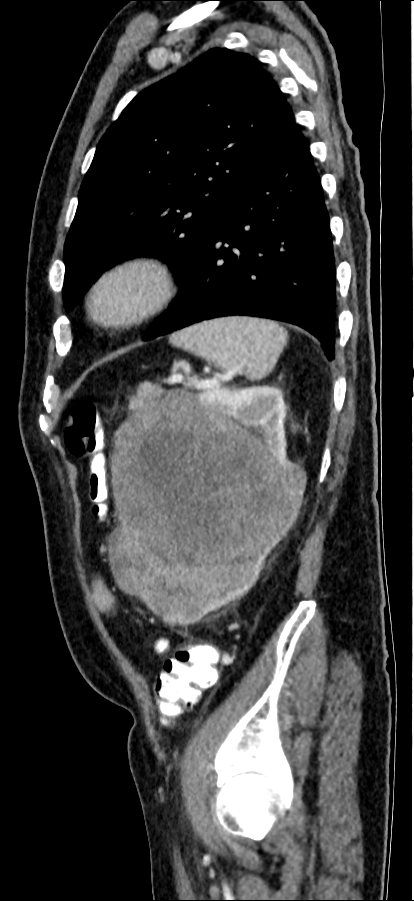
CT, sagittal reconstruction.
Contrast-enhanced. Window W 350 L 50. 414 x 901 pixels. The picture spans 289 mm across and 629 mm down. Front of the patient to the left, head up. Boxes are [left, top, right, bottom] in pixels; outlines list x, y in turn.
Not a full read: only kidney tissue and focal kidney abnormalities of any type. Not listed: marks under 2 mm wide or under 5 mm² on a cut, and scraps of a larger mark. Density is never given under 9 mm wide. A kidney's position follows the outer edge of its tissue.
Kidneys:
Left kidney tissue: outline [262, 385, 278, 387, 283, 392, 283, 398, 286, 402, 287, 409, 285, 427, 286, 452, 289, 462, 288, 463, 283, 463, 277, 457, 276, 454, 272, 452, 267, 443, 263, 442, 261, 439, 256, 438, 252, 433, 244, 428, 240, 422, 236, 422, 236, 419, 233, 417, 232, 414, 222, 412, 214, 408, 208, 408, 208, 405, 201, 403, 198, 397, 198, 392, 212, 391, 225, 387, 233, 389, 245, 389].
164 x 140 mm abnormality of the left kidney, outline [173, 389, 182, 389, 187, 392, 196, 392, 198, 393, 200, 401, 202, 403, 208, 404, 209, 408, 215, 408, 217, 410, 233, 414, 236, 420, 238, 422, 241, 422, 244, 427, 254, 433, 259, 439, 262, 439, 264, 442, 268, 443, 272, 451, 276, 453, 284, 463, 291, 463, 299, 467, 306, 475, 306, 489, 304, 493, 304, 498, 300, 511, 294, 521, 294, 526, 268, 557, 252, 587, 239, 599, 214, 612, 208, 613, 202, 619, 187, 624, 171, 624, 165, 622, 160, 616, 135, 596, 120, 589, 109, 561, 109, 539, 112, 532, 119, 526, 119, 516, 117, 512, 116, 498, 114, 496, 114, 488, 112, 484, 113, 444, 117, 433, 122, 424, 129, 420, 136, 413, 136, 409, 143, 407, 148, 400, 162, 399, 169, 390]; average density 55 HU, lower than the kidney tissue beside it (about 100 HU).